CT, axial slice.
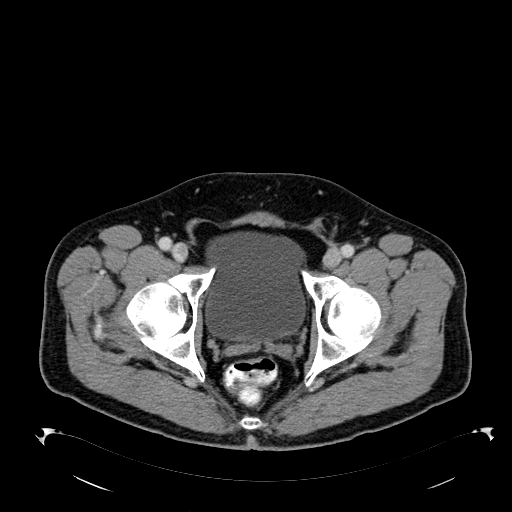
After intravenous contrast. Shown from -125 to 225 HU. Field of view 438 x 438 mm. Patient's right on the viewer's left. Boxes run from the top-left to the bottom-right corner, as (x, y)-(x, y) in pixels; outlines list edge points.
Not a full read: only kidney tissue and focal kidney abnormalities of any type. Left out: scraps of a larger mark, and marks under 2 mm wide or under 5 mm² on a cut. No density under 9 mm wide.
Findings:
No kidney is on this slice, which lies roughly 16 cm below the level of the kidneys.